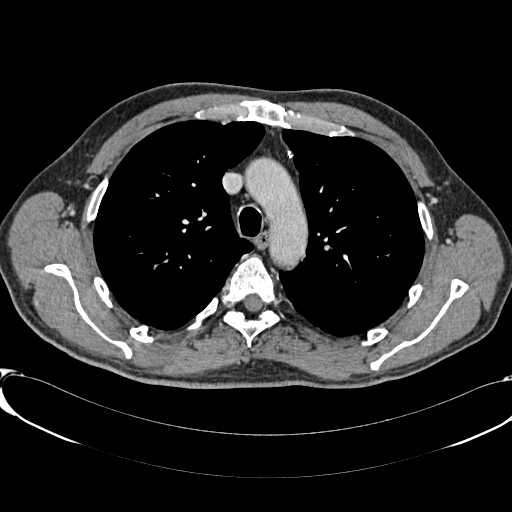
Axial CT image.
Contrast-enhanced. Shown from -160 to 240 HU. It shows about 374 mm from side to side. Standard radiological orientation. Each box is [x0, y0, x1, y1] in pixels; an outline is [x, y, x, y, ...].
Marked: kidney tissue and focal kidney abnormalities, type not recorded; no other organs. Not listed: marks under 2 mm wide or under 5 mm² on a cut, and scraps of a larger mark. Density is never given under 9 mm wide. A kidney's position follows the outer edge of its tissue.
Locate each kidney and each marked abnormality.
The slice lies above the level of the kidneys, by about 18 cm; no kidney tissue is cut.